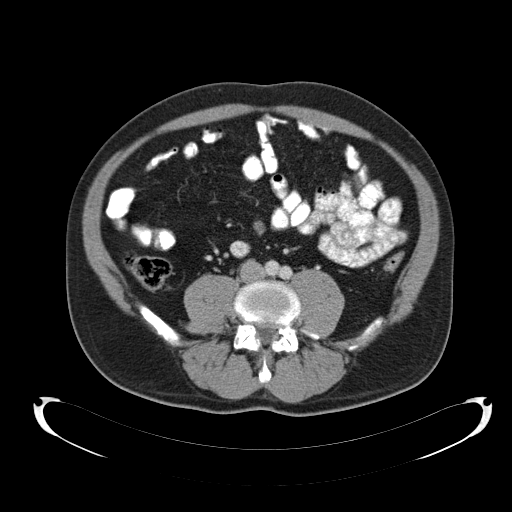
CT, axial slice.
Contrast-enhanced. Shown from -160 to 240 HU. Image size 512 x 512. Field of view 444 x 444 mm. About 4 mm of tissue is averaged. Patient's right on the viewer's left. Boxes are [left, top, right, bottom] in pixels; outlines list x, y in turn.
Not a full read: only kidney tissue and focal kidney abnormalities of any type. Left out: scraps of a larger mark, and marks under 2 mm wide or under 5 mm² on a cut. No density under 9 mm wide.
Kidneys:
The slice lies below the level of the kidneys, by less than 3 cm; no kidney tissue is cut.